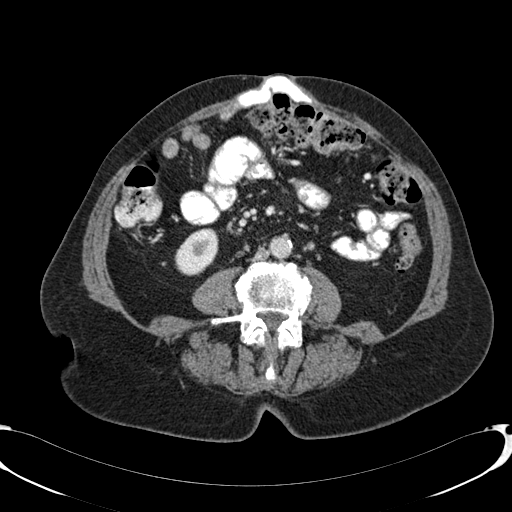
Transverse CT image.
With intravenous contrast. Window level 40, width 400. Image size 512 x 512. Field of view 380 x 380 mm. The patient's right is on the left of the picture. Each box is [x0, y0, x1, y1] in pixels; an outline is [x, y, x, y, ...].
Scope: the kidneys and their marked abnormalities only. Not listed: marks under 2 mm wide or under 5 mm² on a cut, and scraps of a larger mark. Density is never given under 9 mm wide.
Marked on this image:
Right kidney [176, 229, 219, 277], cut through its lower pole. The left kidney is not seen on this cut.
No focal lesion is recorded in the right kidney on this cut.